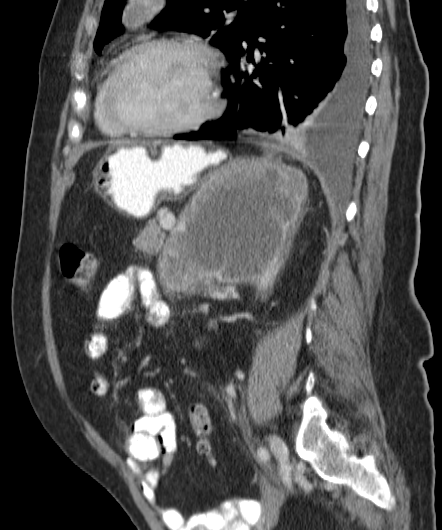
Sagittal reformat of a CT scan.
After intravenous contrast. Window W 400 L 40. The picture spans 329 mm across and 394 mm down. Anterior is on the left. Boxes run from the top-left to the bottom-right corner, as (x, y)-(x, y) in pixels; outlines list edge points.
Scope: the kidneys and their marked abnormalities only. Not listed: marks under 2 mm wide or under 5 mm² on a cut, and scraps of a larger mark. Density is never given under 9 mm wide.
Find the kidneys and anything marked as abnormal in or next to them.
Left kidney tissue: outline (272, 262) (282, 262) (283, 263) (282, 268) (271, 288) (269, 290) (260, 290) (258, 288) (257, 283) (264, 273) (268, 270).
| Finding | Site and notes | Size | Density | Location |
|---|---|---|---|---|
| mass next to the left kidney | more likely arising from the adrenal gland than from the kidney | 133 x 81 mm | average density 35 HU, lower than the kidney tissue beside it (about 90 HU) | outline (240, 156) (248, 156) (256, 159) (274, 159) (285, 165) (294, 167) (302, 174) (306, 183) (306, 197) (297, 220) (286, 232) (281, 249) (273, 259) (265, 273) (259, 278) (247, 282) (223, 283) (218, 286) (220, 288) (202, 290) (195, 294) (166, 292) (163, 288) (157, 264) (162, 248) (175, 226) (179, 215) (192, 195) (198, 190) (206, 179) (228, 167) (230, 163) |
| lesion, left kidney | only its edge is cut here | - | - | (192, 340)-(203, 348) |